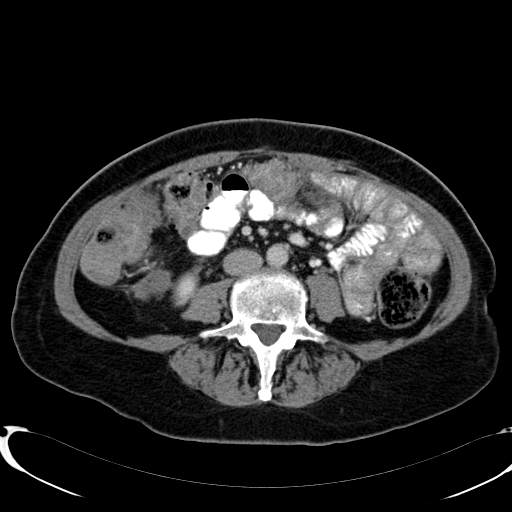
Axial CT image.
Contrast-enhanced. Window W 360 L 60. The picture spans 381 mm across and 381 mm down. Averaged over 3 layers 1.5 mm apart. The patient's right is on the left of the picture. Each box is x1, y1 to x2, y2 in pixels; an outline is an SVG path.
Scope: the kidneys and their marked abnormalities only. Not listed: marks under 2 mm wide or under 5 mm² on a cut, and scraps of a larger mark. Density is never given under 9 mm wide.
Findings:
Right kidney tissue: outline M189 271H192L193 273L198 274V288L196 289L194 296L189 299L187 304L177 306L175 305V301L173 300V286L175 285V282L179 279L181 275L185 273H188Z, cut through its lower pole. The left kidney is not seen on this cut.
No focal abnormality is marked in the right kidney on this image.